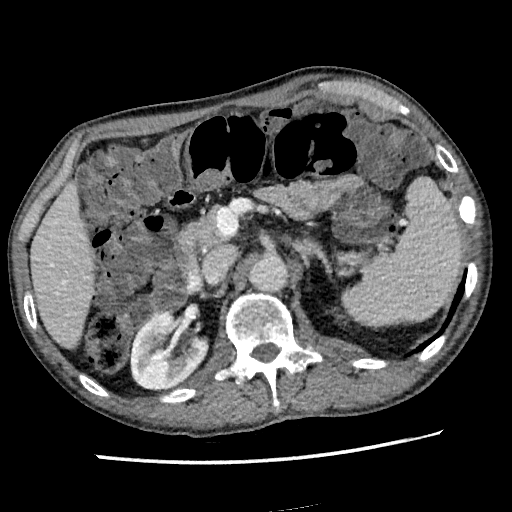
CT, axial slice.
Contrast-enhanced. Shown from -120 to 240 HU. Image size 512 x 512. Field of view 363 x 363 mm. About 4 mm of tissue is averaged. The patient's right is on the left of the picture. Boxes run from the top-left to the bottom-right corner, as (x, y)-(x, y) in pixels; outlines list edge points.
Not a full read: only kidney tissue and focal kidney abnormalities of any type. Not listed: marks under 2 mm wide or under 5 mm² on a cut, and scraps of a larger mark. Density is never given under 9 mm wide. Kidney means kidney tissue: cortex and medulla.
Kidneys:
Right kidney tissue: outline (163, 313) (170, 313) (169, 314) (172, 317) (173, 321) (173, 329) (170, 334) (163, 336) (158, 340) (156, 337) (154, 337) (152, 339) (152, 345) (148, 353) (150, 356) (154, 354) (157, 350) (161, 350) (166, 360) (171, 360) (175, 358) (183, 348) (189, 346) (194, 340) (198, 338) (206, 339) (208, 342) (208, 347) (204, 359) (187, 378) (172, 388) (165, 390) (152, 390) (138, 384) (134, 377) (132, 376) (131, 356) (133, 351) (133, 342) (135, 341) (141, 328) (152, 317) (156, 315) (161, 315), at the level of its mid portion. This cut lies at the very end of the left kidney.
- Lesion of the right kidney, at (147, 336)-(172, 357); only its edge is cut here.